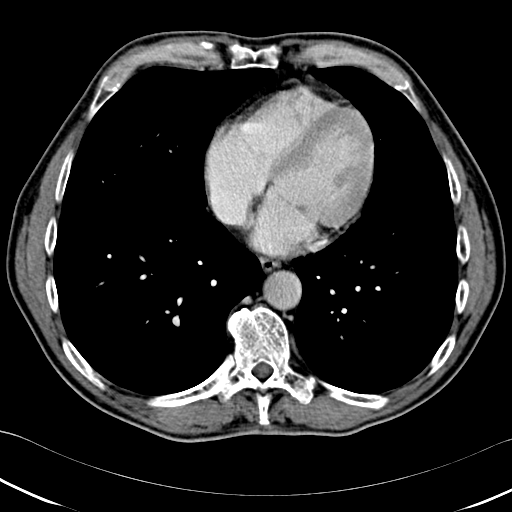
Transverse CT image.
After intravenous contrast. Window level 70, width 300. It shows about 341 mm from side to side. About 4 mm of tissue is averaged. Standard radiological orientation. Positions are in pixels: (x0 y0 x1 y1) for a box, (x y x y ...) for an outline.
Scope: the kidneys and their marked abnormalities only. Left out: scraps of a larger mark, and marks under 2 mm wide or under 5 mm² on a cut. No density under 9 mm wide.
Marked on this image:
The slice lies above the level of the kidneys, by roughly 7 cm; no kidney tissue is cut.